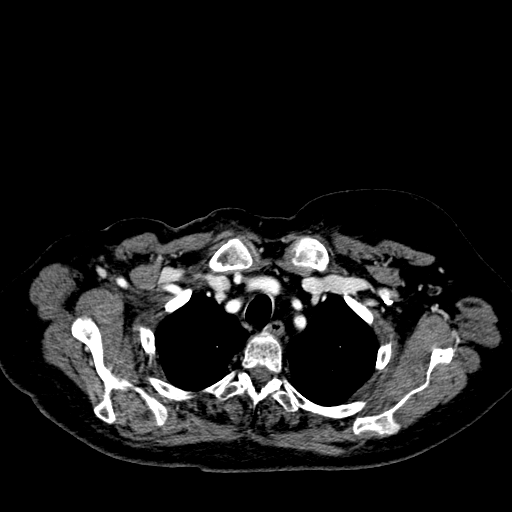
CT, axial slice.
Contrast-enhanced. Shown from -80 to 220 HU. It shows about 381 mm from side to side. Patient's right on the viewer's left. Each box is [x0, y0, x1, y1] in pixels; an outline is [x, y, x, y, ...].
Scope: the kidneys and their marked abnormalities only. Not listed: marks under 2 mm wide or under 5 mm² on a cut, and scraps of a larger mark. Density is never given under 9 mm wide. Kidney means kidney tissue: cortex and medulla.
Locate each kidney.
This slice is about 18 cm above the level of the kidneys and shows no kidney.
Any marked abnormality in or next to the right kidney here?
No.
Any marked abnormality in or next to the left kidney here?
No.